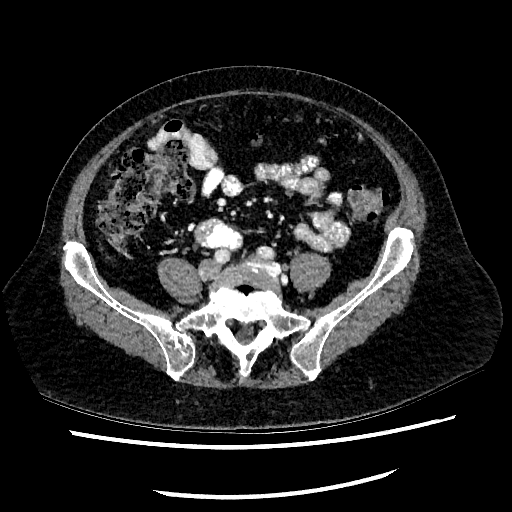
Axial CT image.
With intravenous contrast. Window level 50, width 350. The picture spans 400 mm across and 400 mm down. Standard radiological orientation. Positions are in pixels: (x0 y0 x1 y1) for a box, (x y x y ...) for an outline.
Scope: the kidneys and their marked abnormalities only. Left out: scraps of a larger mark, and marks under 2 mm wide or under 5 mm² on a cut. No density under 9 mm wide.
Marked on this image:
The slice lies below the level of the kidneys, by less than 3 cm; no kidney tissue is cut.